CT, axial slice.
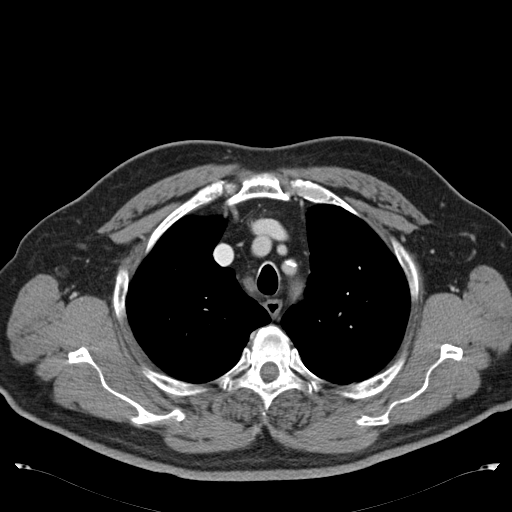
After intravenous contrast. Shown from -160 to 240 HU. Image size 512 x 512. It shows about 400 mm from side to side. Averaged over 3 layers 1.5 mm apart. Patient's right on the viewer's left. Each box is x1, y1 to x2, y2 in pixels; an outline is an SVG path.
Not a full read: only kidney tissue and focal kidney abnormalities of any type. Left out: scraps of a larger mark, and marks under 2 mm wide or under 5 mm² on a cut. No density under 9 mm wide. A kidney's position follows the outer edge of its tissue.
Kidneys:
This slice is roughly 22 cm above the level of the kidneys and shows no kidney.